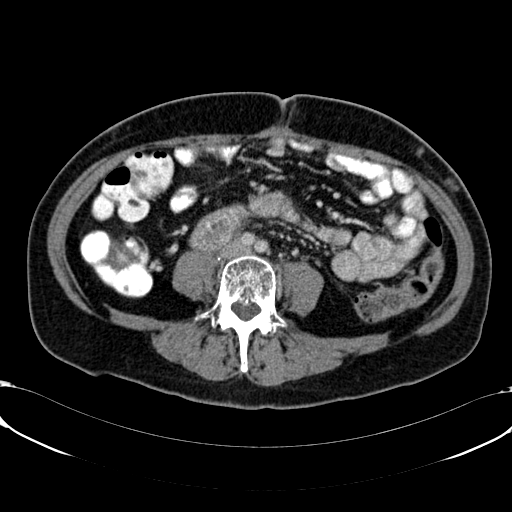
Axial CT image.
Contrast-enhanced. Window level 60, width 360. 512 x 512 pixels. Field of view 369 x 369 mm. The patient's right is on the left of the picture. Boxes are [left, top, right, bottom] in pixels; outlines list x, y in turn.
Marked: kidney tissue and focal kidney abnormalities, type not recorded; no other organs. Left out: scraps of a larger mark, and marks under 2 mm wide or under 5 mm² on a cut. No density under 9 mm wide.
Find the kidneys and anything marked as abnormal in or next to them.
No kidney is on this slice, which lies less than 3 cm below the level of the kidneys.